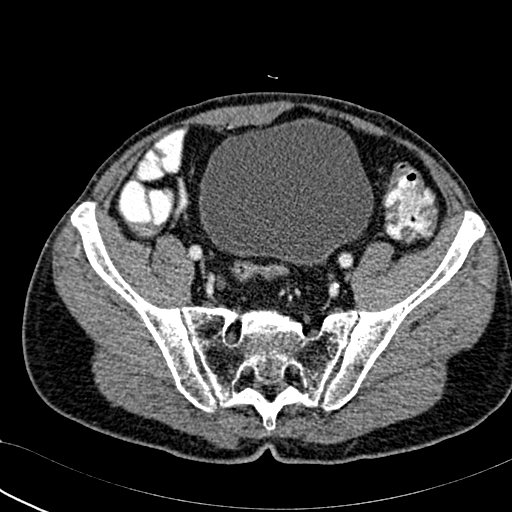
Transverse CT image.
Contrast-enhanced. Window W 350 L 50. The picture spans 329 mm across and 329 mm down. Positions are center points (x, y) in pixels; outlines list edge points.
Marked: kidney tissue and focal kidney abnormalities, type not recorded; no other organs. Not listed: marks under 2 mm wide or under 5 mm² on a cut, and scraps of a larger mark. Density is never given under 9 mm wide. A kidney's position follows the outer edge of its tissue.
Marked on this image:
No kidney is on this slice, which lies roughly 10 cm below the level of the kidney.